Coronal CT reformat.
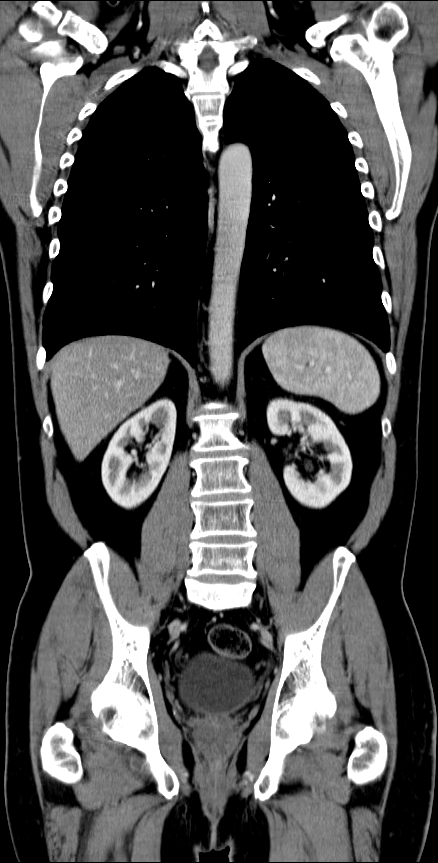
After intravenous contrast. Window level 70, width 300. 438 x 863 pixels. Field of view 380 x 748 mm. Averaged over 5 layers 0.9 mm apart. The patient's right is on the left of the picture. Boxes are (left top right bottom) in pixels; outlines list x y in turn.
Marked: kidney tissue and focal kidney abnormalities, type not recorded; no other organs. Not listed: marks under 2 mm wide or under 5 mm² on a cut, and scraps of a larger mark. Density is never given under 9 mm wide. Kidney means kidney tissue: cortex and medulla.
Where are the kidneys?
Right kidney (99 396 179 510). Left kidney (265 396 355 510).
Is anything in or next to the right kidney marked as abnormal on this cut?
No. The right kidney shows no marked lesion here.
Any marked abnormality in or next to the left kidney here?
No. No focal abnormality is marked in the left kidney on this image.